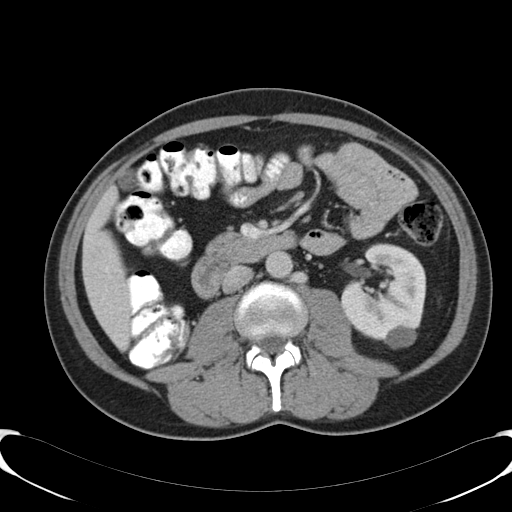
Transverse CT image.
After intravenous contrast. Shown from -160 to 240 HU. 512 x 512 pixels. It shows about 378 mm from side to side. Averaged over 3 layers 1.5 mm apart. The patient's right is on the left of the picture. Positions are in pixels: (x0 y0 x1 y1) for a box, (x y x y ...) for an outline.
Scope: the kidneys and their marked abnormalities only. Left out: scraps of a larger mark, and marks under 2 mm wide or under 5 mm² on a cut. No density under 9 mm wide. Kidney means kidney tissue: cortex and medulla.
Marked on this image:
The right kidney is absent. Left kidney tissue: outline (374 244 393 245 409 252 420 262 425 272 426 278 426 292 424 297 423 313 420 323 416 329 405 327 402 325 398 326 388 333 385 340 379 340 370 337 353 326 342 306 342 294 350 285 357 284 373 298 376 298 385 294 389 287 395 281 396 279 394 275 388 269 375 264 370 264 365 259 365 250 369 246), at the level of its mid portion.
| Finding and side | Description | Size on this cut | Attenuation | Position |
|---|---|---|---|---|
| abnormality, left kidney | posterior part | 23 by 17 mm | attenuation near 20 HU, lower than the kidney tissue beside it (about 150 HU) | (384 324 417 349) |